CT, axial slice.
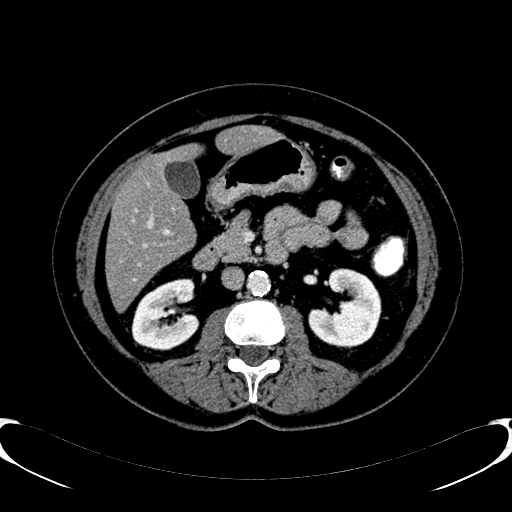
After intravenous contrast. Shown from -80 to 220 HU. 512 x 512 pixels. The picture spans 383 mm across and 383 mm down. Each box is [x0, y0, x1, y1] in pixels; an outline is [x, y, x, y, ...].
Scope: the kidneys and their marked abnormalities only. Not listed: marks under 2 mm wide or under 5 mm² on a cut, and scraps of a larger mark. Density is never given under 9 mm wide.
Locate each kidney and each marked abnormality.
Right kidney tissue: outline [181, 278, 191, 279, 195, 283, 193, 298, 175, 297, 173, 300, 171, 300, 171, 302, 164, 309, 163, 316, 160, 320, 160, 325, 162, 327, 172, 325, 184, 314, 192, 314, 197, 317, 199, 325, 195, 333, 189, 340, 173, 348, 165, 350, 143, 346, 136, 342, 133, 339, 132, 335, 132, 324, 134, 314, 140, 302, 146, 294, 151, 292, 156, 287], at the level of its middle third. Left kidney tissue: outline [338, 269, 353, 270, 362, 274, 375, 285, 380, 296, 381, 315, 378, 325, 372, 337, 361, 345, 341, 346, 326, 343, 315, 334, 308, 322, 308, 316, 311, 309, 320, 309, 331, 315, 339, 315, 339, 305, 343, 302, 349, 302, 353, 298, 346, 289, 343, 292, 335, 292, 331, 288, 329, 277, 334, 270], cut through its middle third.
No focal abnormality is marked in either kidney on this image.